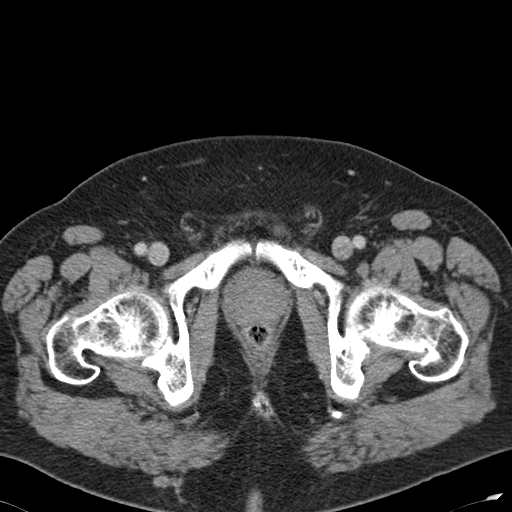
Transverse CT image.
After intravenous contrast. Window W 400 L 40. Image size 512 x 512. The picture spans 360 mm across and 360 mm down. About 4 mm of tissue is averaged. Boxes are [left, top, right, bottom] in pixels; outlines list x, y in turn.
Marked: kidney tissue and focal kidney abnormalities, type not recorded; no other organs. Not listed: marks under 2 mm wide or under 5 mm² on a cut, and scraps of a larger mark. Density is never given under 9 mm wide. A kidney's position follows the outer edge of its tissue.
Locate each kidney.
The slice lies below the level of the kidneys, by about 21 cm; no kidney tissue is cut.
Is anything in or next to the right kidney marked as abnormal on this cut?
No.
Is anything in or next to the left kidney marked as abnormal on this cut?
No.